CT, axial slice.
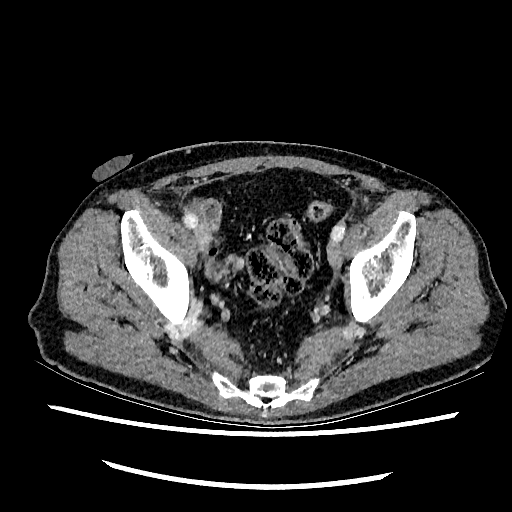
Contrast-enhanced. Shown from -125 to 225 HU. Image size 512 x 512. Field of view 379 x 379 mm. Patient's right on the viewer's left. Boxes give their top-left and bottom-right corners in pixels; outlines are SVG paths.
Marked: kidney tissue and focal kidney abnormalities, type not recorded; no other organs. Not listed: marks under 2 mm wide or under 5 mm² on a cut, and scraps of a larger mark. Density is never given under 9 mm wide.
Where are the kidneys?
No kidney is on this slice, which lies about 14 cm below the level of the kidneys.
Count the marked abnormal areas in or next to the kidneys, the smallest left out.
None.